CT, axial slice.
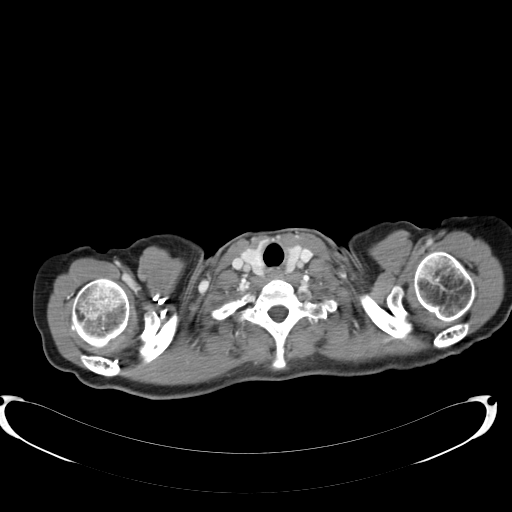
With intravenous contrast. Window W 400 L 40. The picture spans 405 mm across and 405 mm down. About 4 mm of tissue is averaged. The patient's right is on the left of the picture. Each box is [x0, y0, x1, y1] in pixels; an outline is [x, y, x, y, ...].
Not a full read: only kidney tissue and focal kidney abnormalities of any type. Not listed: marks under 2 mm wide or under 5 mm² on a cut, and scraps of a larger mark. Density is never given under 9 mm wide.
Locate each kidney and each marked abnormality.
This slice is about 27 cm above the level of the kidney and shows no kidney.